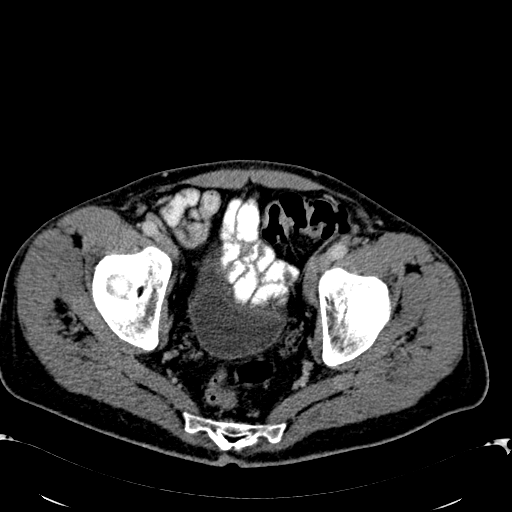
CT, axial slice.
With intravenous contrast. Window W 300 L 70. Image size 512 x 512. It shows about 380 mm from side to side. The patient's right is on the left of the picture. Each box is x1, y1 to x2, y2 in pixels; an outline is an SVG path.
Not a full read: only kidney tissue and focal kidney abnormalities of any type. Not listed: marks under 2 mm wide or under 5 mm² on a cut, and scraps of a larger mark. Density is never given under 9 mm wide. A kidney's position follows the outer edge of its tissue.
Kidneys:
No kidney is on this slice, which lies about 7 cm below the level of the kidneys.